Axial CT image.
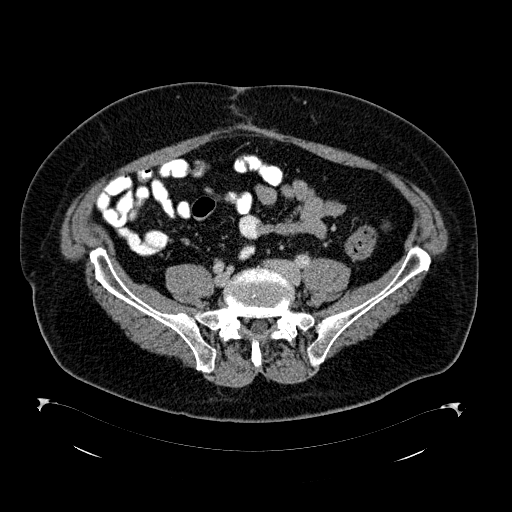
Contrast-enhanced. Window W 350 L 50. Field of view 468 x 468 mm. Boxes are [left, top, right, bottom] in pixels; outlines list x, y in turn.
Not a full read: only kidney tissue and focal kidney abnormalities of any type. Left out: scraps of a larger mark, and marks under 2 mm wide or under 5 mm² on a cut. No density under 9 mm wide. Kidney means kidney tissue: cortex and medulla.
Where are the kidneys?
No kidney is on this slice, which lies about 9 cm below the level of the kidneys.
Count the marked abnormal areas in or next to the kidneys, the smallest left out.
None.